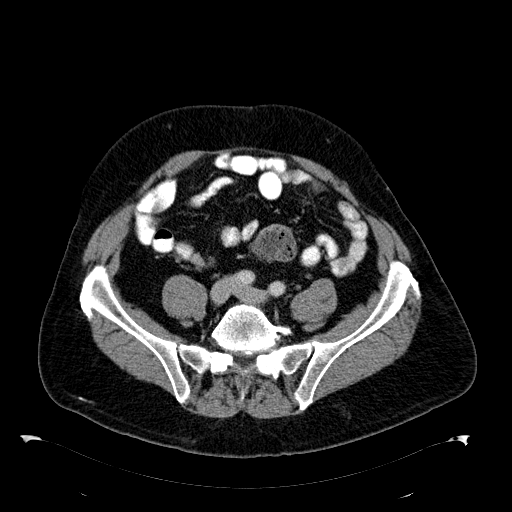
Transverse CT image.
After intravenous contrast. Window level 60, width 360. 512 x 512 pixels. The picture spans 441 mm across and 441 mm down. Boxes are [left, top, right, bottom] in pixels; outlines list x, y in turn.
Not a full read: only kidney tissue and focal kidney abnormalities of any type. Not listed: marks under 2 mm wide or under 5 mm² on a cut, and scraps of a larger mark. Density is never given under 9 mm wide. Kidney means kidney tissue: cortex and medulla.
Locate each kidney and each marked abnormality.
No kidney is on this slice, which lies roughly 8 cm below the level of the kidneys.